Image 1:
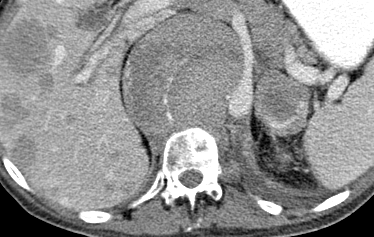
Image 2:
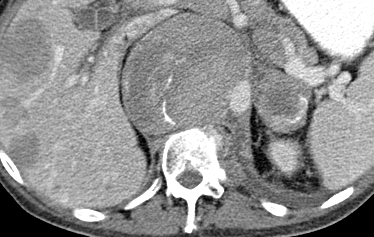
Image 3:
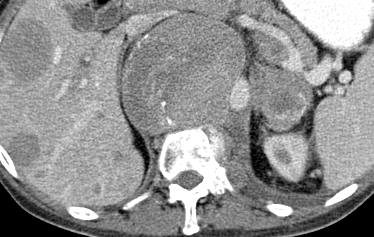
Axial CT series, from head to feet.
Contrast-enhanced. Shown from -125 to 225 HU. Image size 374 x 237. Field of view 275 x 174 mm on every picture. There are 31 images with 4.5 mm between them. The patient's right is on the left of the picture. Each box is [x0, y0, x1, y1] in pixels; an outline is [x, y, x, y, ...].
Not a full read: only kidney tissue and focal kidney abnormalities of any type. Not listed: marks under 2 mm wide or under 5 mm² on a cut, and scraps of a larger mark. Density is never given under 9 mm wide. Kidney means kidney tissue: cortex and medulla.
The left kidney comes into view on image 2. Images 1 to 3: no focal abnormality recorded.
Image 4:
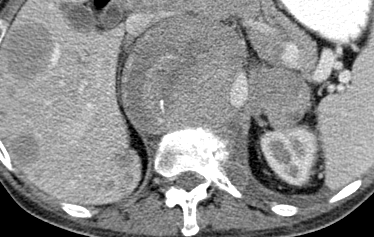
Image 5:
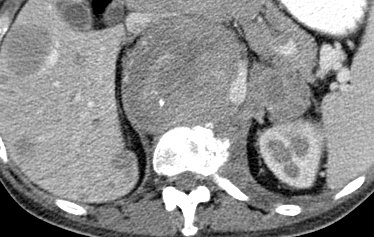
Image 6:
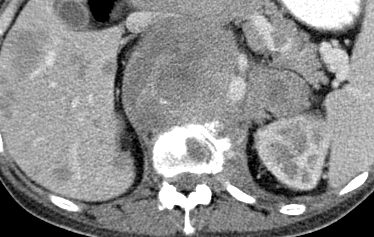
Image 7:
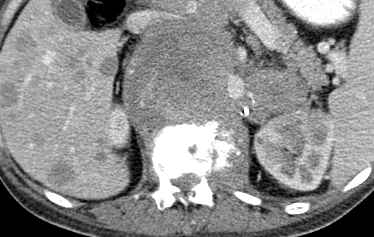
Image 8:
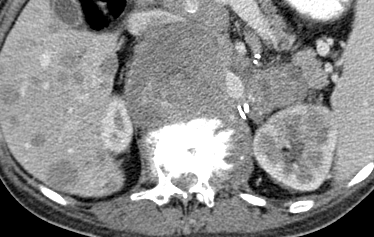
The right kidney comes into view on image 7. Image 7: right kidney [107, 105, 130, 147] and left kidney [253, 109, 335, 193]. Left renal focal abnormality, on image 7 at [257, 137, 263, 144]; smaller than 5 mm in this plane.
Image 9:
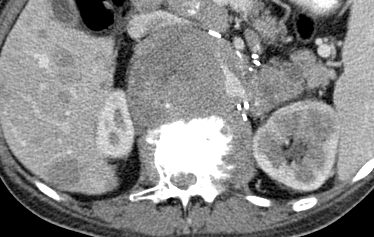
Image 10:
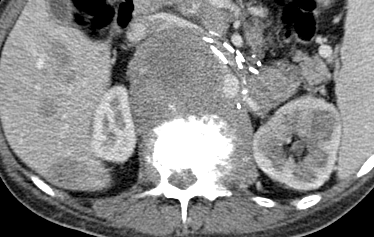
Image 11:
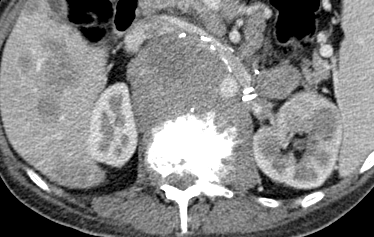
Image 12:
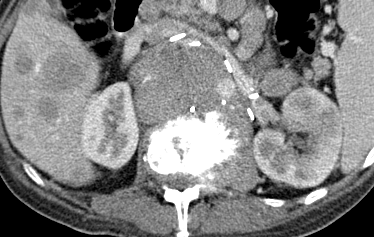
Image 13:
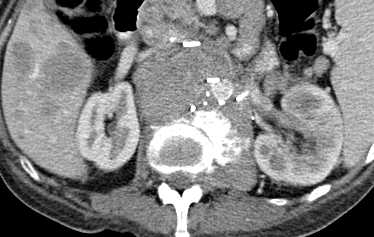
Image 10: right kidney [91, 85, 137, 164] and left kidney [251, 96, 342, 191]. Images 9 to 13: no focal abnormality recorded.
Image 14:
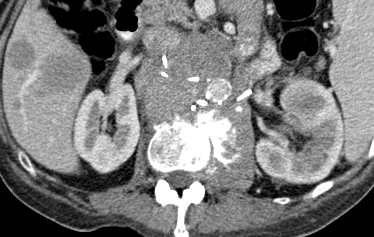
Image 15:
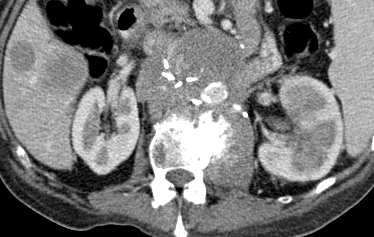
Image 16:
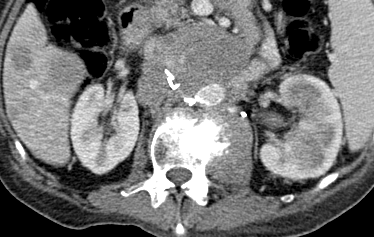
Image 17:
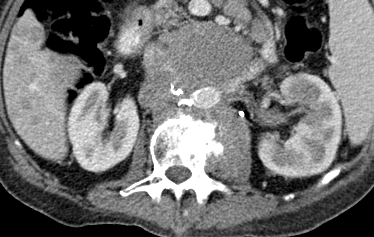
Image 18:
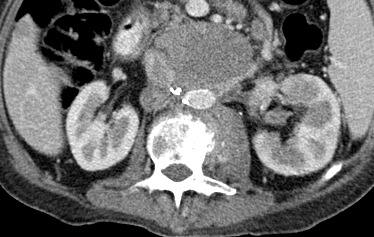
Image 15: right kidney [72, 87, 142, 176] and left kidney [257, 76, 345, 182]. Images 14 to 18: no focal abnormality recorded.
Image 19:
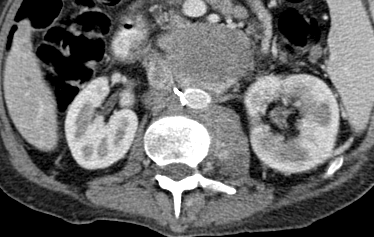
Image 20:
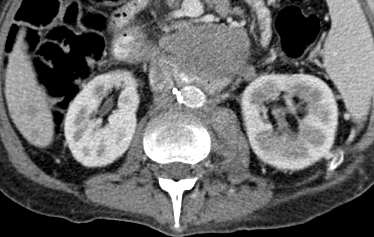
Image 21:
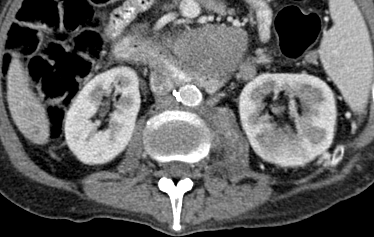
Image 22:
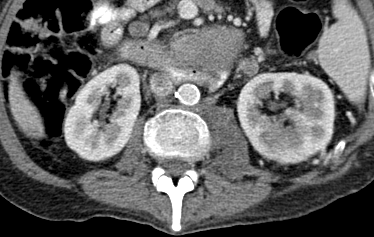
On image 20, right kidney [63, 70, 140, 168] and left kidney [240, 72, 339, 171]. No focal abnormality is marked on images 19 to 22.
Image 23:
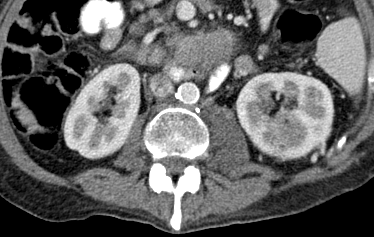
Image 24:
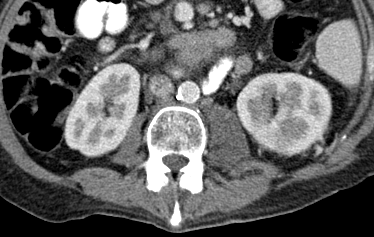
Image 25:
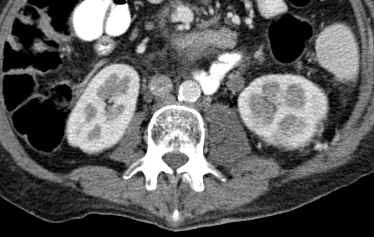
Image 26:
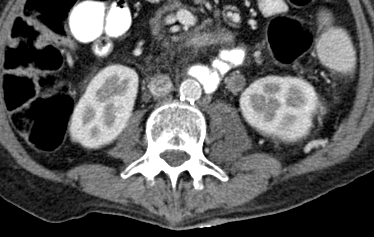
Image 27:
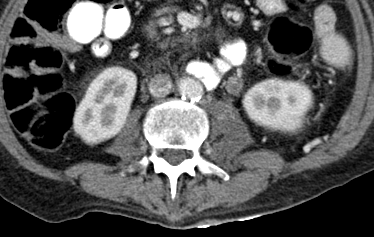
Image 27: right kidney [72, 64, 139, 146] and left kidney [242, 79, 313, 133]. No focal abnormality is marked on images 23 to 27.
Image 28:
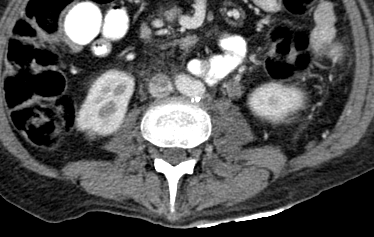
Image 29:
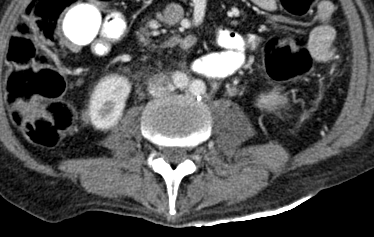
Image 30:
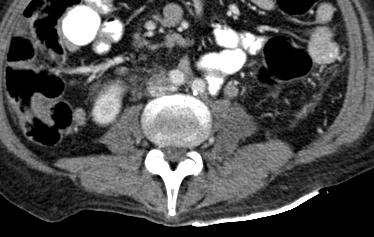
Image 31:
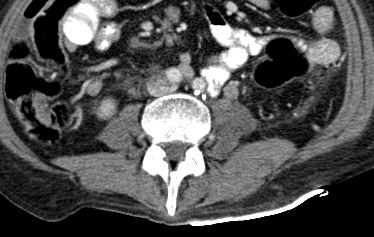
Image 30: right kidney [92, 82, 125, 126]. No focal abnormality is marked on images 28 to 31. Left kidney: last seen on image 29. Right kidney: last seen on image 31.
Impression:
The right kidney measures about 11.5 cm from pole to pole (tissue volume about 190 mL), with no marked focal abnormalities.
Left kidney: about 13.5 cm long, about 300 mL of kidney tissue, one marked focal abnormality.